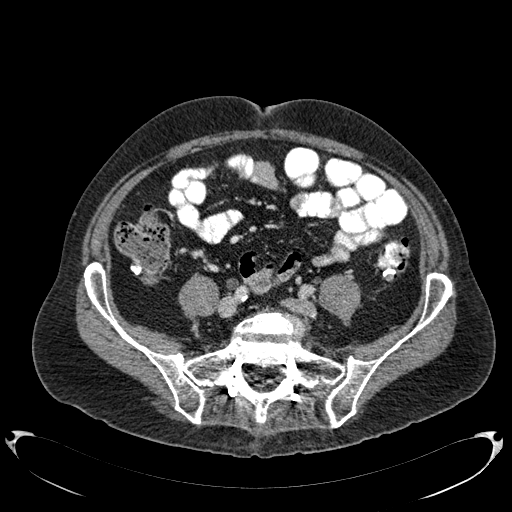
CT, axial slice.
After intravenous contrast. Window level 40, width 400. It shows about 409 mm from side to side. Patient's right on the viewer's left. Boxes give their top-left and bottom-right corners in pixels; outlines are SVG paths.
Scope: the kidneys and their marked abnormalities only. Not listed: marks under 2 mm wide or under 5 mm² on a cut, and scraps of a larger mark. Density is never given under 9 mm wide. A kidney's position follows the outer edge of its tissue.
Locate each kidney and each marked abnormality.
No kidney is on this slice, which lies about 7 cm below the level of the kidneys.